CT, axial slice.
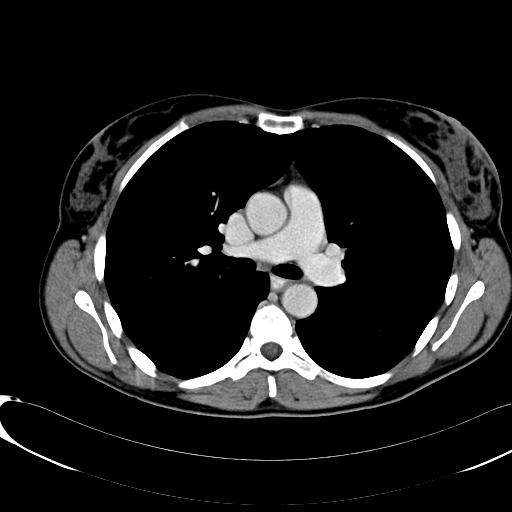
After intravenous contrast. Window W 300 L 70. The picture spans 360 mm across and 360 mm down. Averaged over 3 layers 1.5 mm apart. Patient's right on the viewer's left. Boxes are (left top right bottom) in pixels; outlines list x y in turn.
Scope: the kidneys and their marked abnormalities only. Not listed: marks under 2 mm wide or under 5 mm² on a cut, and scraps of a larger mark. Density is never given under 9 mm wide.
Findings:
This slice is about 13 cm above the level of the kidneys and shows no kidney.